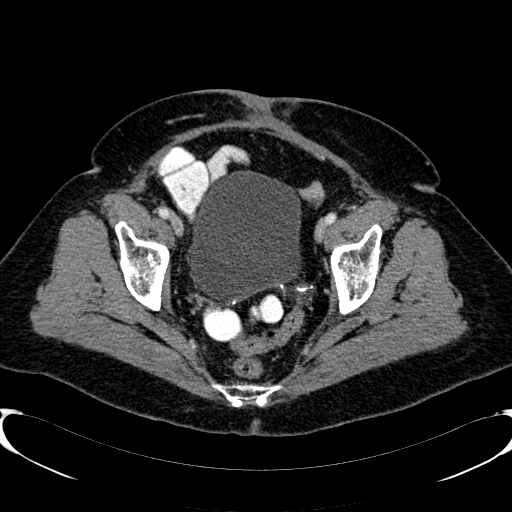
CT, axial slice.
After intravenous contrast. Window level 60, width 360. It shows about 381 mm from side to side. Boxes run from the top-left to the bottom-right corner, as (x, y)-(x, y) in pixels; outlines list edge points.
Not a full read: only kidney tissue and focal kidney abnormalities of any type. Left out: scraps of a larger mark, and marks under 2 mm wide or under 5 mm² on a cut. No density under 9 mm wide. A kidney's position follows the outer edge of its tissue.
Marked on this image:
This slice is about 13 cm below the level of the kidneys and shows no kidney.